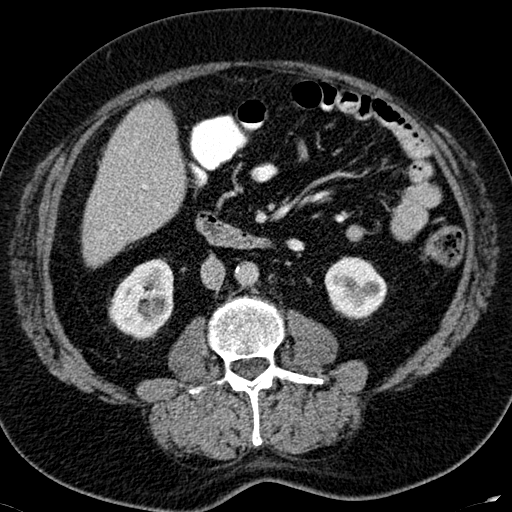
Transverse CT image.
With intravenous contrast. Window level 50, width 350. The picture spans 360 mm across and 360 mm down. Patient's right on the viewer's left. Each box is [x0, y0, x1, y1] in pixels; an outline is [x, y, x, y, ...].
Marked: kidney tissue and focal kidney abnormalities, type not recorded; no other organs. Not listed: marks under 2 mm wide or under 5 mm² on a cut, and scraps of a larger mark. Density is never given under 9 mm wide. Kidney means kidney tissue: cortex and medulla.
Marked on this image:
Right kidney tissue: outline [154, 259, 162, 259, 162, 261, 165, 262, 171, 269, 173, 274, 174, 306, 172, 307, 171, 316, 155, 332, 154, 336, 139, 338, 135, 337, 133, 334, 125, 333, 124, 331, 119, 329, 117, 325, 112, 321, 110, 313, 111, 304, 119, 284, 123, 282, 129, 274, 133, 272, 138, 266, 143, 265, 146, 262, 150, 262], cut through its lower pole. Left kidney tissue: outline [344, 257, 357, 257, 358, 259, 370, 263, 375, 271, 380, 274, 384, 279, 385, 285, 387, 286, 387, 293, 385, 294, 381, 306, 377, 310, 375, 310, 370, 316, 361, 317, 360, 319, 356, 319, 355, 317, 348, 317, 345, 314, 341, 313, 340, 311, 336, 310, 333, 303, 331, 302, 329, 291, 326, 287, 326, 274, 334, 263, 336, 263, 338, 260, 343, 259], at the level of its lower pole.
20 x 13 mm abnormality of the right kidney, at [140, 296, 167, 322]; mean about 50 HU, lower than the kidney tissue beside it (about 145 HU). Abnormality of the left kidney, lateral part, 13 x 10 mm, at [361, 281, 381, 297]; average density 40 HU, lower than the kidney tissue beside it (about 150 HU).
Impression: two marked abnormalities on this image; the largest, on the right, measures 20 x 13 mm.